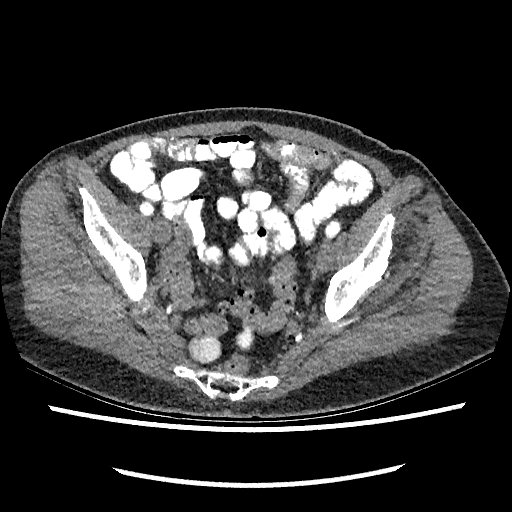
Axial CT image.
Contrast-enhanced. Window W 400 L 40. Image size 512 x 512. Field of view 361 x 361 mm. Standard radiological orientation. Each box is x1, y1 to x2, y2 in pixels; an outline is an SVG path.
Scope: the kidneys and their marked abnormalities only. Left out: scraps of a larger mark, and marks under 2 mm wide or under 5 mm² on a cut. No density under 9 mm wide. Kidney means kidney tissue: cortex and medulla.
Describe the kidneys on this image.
This slice is roughly 9 cm below the level of the kidneys and shows no kidney.